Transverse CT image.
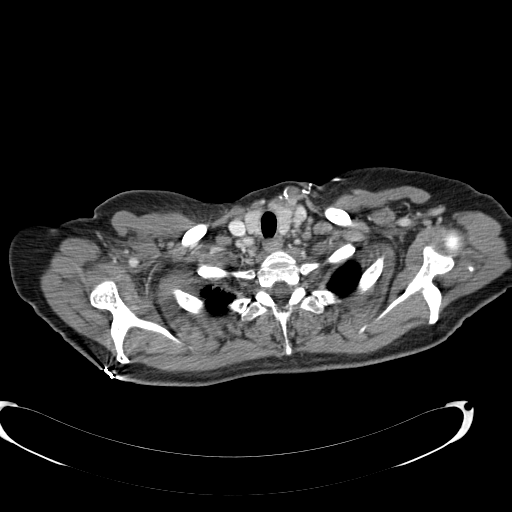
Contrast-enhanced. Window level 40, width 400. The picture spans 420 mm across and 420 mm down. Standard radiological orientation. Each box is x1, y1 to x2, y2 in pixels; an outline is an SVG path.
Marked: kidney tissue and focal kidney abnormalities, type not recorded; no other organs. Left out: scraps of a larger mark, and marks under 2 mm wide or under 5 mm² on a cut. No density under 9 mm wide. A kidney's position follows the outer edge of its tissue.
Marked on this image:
No kidney is on this slice, which lies about 24 cm above the level of the kidneys.